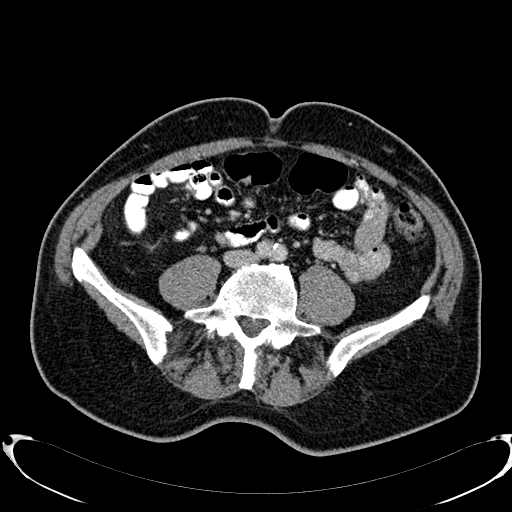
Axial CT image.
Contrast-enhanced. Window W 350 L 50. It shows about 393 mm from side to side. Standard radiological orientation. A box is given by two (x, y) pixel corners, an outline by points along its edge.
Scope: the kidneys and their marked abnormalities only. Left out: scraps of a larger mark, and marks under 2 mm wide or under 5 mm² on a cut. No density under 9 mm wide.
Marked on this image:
No kidney is on this slice, which lies less than 3 cm below the level of the kidneys.